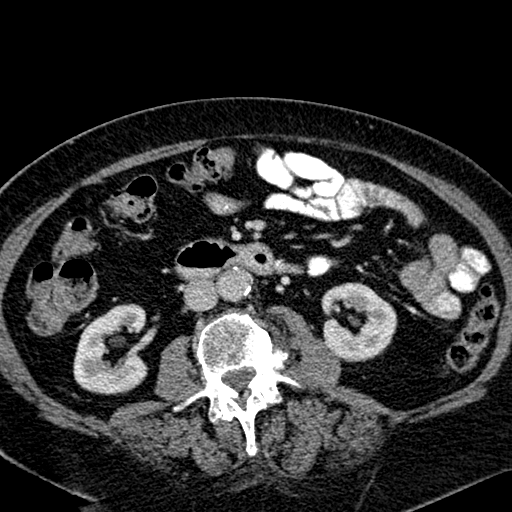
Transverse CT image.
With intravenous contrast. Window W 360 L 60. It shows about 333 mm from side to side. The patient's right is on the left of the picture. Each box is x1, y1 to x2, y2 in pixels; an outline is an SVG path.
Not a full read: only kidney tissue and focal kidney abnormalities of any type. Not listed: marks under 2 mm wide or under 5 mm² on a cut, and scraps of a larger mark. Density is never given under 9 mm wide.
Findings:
Right kidney tissue: outline M126 304L137 305L139 308L143 309V311L145 312V326L140 332H136V330H128L127 327L124 326L121 327L118 331L112 332L111 334L107 335L105 341L103 342L105 343V354L103 355V360L109 361L112 364H116L118 361L122 360L128 355H135L136 357L140 358L141 362L146 366L145 378L141 381L140 384L133 387L132 389H129L128 391L116 392L115 394H101L100 392H95L91 391L90 389H86L78 383L73 372V363L75 355L77 354L78 343L80 342L81 335L86 330V327L89 324L93 323L97 318L102 317L112 309L116 308L117 306Z. Left kidney tissue: outline M347 283L364 284L368 288L372 289L379 297L383 298L385 301L391 304L392 308L395 311V314L397 315V326L395 327V332L392 336L391 343L388 344L386 349H384L380 354L376 355L375 357L368 358L367 360H344L343 358L338 357L332 351V348L324 340V323L329 318H335L341 326L346 327L348 331L355 335H356L360 331L361 326L366 322V315L363 312L357 311L356 309L347 306L342 301H339L335 305V311H333L331 315L324 314L323 304L321 303L324 294L329 289L334 288L335 286H340L341 284Z.
No focal abnormality is recorded in either kidney on this cut.